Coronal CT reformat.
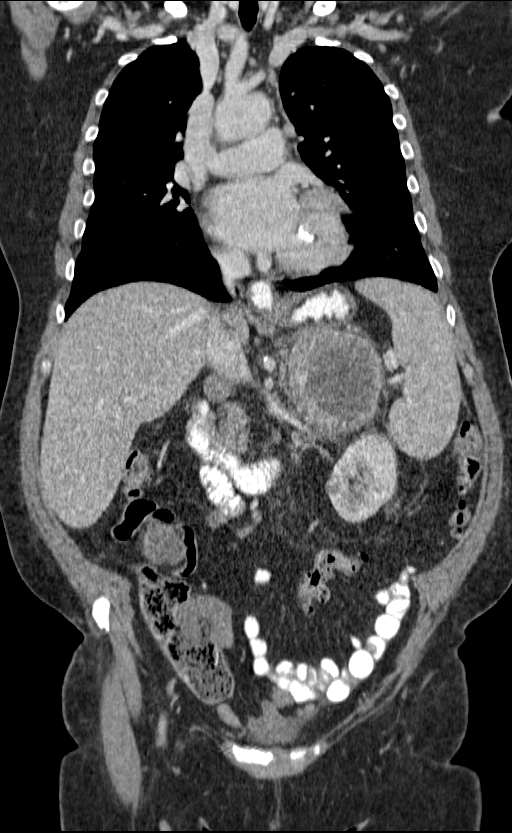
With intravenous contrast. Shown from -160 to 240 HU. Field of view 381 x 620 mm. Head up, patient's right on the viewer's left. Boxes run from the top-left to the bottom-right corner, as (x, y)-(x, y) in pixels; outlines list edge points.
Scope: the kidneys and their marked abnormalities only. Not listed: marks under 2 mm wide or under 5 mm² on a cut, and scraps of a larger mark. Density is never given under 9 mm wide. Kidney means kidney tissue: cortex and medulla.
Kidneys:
No right kidney on this image. Left kidney tissue: outline (364, 435) (379, 435) (392, 445) (396, 456) (398, 479) (396, 481) (394, 495) (386, 504) (384, 504) (379, 509) (375, 516) (361, 524) (349, 524) (341, 518) (333, 507) (332, 501) (329, 498) (329, 494) (334, 494) (340, 490) (339, 484) (338, 482) (335, 486) (329, 486) (328, 480) (332, 475) (333, 468) (339, 462) (345, 450) (356, 440).
[{"finding": "mass next to the left kidney", "size": "84 x 67 mm", "density": "about 40 HU inside", "notes": "more likely arising from the adrenal gland than from the kidney", "location": "outline (316, 329) (332, 329) (335, 331) (339, 331) (341, 333) (346, 333) (348, 335) (356, 335) (358, 337) (365, 337) (369, 339) (375, 351) (378, 361) (379, 395) (373, 406) (371, 415) (366, 423) (358, 427) (356, 431) (353, 431) (342, 436) (341, 439) (333, 439) (320, 433) (321, 430) (318, 424) (313, 419) (307, 417) (300, 411) (293, 395) (293, 390) (289, 379) (289, 375) (291, 374) (291, 339) (302, 333) (313, 331)"},
{"finding": "focal abnormality", "kidney": "left", "site": "medial part", "size": "12 x 8 mm", "location": "(324, 481)-(341, 495)"}]